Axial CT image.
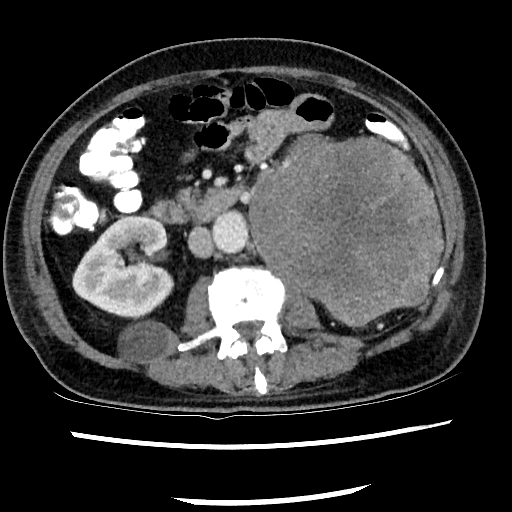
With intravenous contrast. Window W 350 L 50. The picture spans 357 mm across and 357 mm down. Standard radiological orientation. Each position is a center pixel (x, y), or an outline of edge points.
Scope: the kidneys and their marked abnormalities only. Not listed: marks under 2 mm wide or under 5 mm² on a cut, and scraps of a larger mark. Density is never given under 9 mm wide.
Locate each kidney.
Right kidney tissue: outline (136, 217) (146, 217) (153, 219) (157, 222) (161, 222) (163, 228) (165, 229) (166, 245) (165, 247) (157, 248) (156, 250) (154, 248) (148, 247) (147, 245) (143, 244) (142, 242) (133, 242) (132, 244) (127, 245) (125, 248) (118, 252) (118, 263) (126, 268) (138, 267) (139, 265) (151, 265) (152, 267) (162, 268) (163, 270) (168, 272) (171, 275) (172, 279) (174, 280) (174, 290) (159, 307) (157, 307) (151, 313) (147, 314) (145, 317) (119, 317) (115, 314) (103, 311) (101, 308) (96, 307) (89, 301) (83, 300) (79, 295) (77, 295) (75, 289) (73, 288) (73, 277) (77, 267) (79, 266) (87, 251) (99, 240) (99, 238) (113, 224) (115, 224) (120, 219), cut through its interpolar region. On the left, this cut meets only the abnormality; it joins the kidney tissue on other slices.
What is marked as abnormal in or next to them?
The left kidney has an abnormality of 143 mm, outline (306, 135) (322, 136) (339, 141) (380, 138) (402, 150) (418, 169) (438, 213) (441, 225) (441, 234) (443, 236) (444, 243) (444, 252) (442, 252) (440, 255) (435, 271) (425, 290) (424, 299) (419, 305) (415, 307) (396, 307) (390, 309) (390, 312) (379, 313) (375, 319) (365, 324) (367, 326) (352, 327) (342, 323) (330, 310) (329, 307) (324, 303) (312, 301) (316, 299) (308, 296) (293, 292) (280, 281) (271, 268) (266, 264) (257, 243) (251, 220) (249, 210) (250, 197) (260, 179) (266, 173) (273, 169) (276, 169) (279, 166) (289, 146) (298, 138); mean about 50 HU.
The right kidney shows no marked abnormality here.